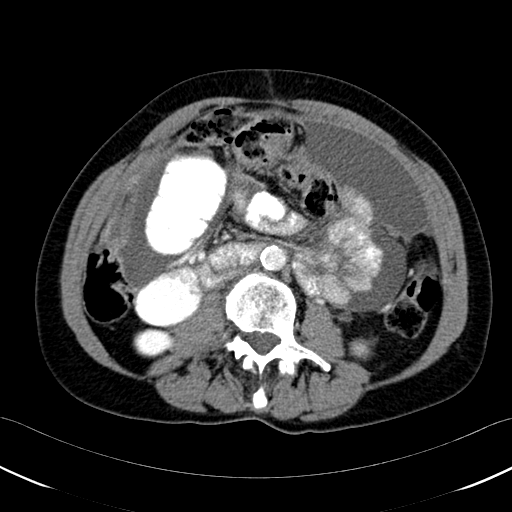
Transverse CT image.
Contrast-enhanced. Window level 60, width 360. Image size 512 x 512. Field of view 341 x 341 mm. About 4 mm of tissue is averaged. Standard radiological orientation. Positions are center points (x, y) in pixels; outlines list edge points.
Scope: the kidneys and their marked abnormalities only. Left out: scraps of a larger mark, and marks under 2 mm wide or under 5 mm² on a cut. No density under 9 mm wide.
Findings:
Right kidney tissue: outline (148, 329) (157, 329) (159, 332) (168, 333) (171, 336) (171, 338) (173, 339) (173, 347) (170, 350) (166, 350) (164, 353) (159, 354) (158, 356) (144, 356) (143, 354) (141, 354) (138, 351) (137, 338) (138, 335) (140, 335) (143, 332) (146, 332), at the level of its lower third. Left kidney center (360, 349).
No lesion is recorded in either kidney on this cut.